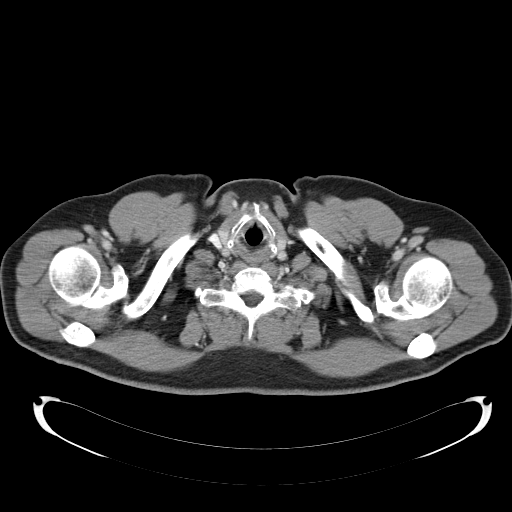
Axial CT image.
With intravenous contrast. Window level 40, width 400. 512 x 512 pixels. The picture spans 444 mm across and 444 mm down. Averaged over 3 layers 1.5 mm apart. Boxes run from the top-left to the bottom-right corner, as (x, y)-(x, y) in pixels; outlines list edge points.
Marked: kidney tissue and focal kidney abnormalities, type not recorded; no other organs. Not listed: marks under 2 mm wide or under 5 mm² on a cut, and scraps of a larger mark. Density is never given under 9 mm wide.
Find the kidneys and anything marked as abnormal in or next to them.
This slice is about 30 cm above the level of the kidneys and shows no kidney.